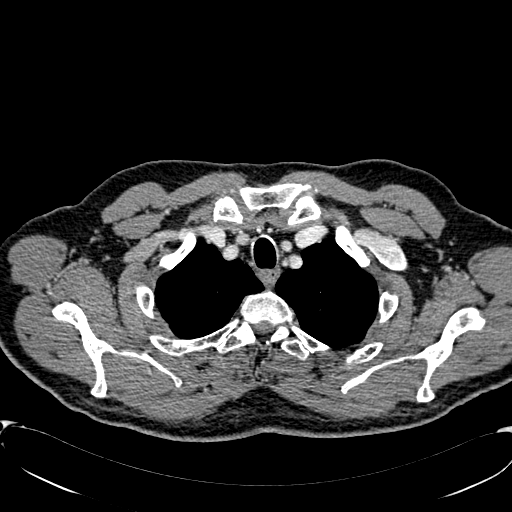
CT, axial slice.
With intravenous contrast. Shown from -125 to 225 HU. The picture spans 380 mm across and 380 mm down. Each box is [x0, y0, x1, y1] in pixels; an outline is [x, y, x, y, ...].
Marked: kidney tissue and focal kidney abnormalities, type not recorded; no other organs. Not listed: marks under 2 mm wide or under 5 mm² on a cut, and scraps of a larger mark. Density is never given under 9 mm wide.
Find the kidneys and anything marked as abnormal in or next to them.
This slice is roughly 24 cm above the level of the kidney and shows no kidney.